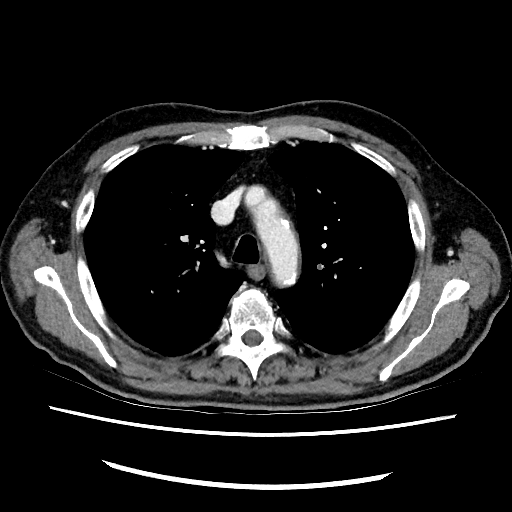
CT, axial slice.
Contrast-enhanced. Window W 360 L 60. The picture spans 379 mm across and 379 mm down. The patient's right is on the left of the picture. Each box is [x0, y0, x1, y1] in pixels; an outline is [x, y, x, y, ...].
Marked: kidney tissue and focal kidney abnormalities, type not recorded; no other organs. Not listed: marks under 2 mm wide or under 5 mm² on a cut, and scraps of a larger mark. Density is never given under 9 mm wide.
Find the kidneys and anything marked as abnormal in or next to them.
No kidney is on this slice, which lies about 20 cm above the level of the kidneys.